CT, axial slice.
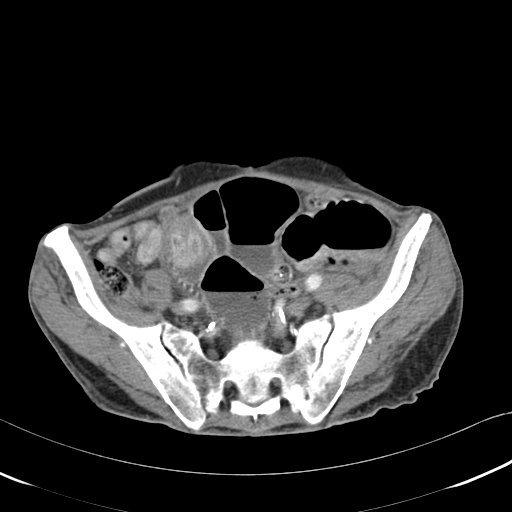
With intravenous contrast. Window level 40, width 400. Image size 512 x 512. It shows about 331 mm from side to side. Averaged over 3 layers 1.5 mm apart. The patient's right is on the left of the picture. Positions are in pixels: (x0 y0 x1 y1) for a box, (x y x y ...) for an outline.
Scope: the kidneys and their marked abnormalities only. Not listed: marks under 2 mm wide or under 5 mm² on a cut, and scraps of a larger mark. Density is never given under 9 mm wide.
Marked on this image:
This slice is roughly 12 cm below the level of the kidneys and shows no kidney.